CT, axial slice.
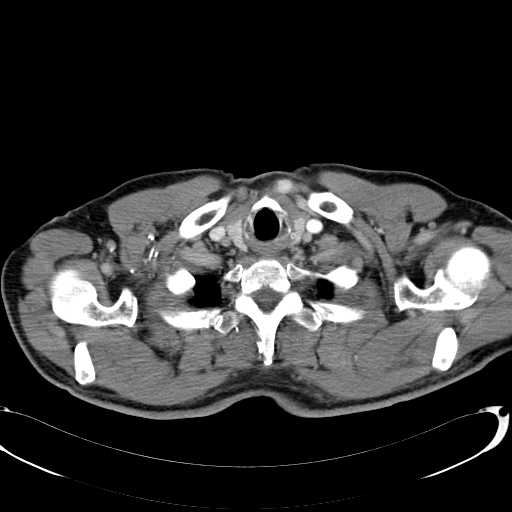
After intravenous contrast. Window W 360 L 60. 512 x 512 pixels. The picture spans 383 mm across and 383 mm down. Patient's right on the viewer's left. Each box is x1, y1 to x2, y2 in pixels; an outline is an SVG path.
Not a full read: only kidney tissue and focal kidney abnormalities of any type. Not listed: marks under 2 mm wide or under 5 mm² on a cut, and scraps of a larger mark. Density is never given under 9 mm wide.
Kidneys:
This slice is roughly 30 cm above the level of the kidneys and shows no kidney.